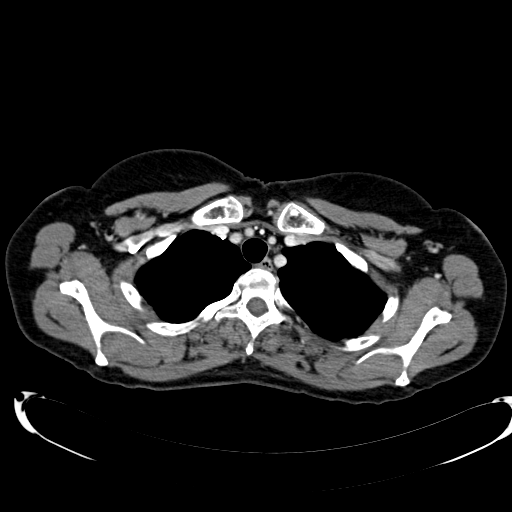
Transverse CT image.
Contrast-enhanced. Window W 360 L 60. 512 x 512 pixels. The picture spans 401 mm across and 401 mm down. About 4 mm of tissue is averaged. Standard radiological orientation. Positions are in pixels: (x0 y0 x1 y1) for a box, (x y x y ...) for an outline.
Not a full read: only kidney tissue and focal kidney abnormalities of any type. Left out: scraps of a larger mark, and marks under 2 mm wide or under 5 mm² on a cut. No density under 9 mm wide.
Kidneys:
The slice lies above the level of the kidneys, by about 25 cm; no kidney tissue is cut.